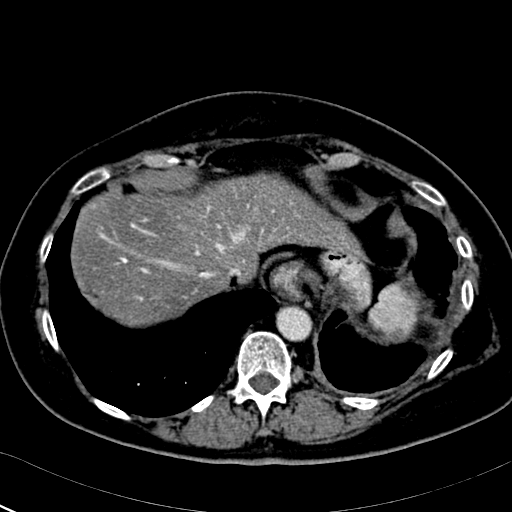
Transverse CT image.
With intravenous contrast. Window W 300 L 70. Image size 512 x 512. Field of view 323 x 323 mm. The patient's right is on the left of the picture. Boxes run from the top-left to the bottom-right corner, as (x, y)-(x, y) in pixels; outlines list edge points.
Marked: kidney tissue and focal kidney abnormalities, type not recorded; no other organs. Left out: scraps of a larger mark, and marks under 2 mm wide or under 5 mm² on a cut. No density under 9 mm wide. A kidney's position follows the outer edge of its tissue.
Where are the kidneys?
The slice lies above the level of the kidneys, by roughly 4 cm; no kidney tissue is cut.
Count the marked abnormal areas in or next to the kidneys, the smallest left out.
None.